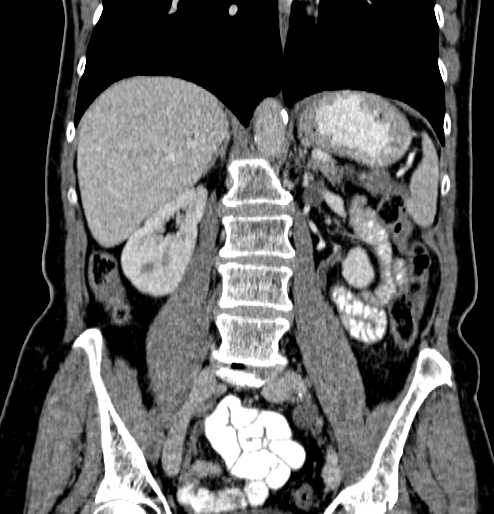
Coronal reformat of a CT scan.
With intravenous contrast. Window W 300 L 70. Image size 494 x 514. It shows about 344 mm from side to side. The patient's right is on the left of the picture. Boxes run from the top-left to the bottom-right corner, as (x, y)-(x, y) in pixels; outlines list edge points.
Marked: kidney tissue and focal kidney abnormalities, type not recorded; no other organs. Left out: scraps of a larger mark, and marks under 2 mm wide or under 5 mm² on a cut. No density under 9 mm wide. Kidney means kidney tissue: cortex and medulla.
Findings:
Right kidney (119, 185)-(210, 297). Left kidney tissue: (340, 245)-(376, 290).
No abnormality is recorded in either kidney on this cut.